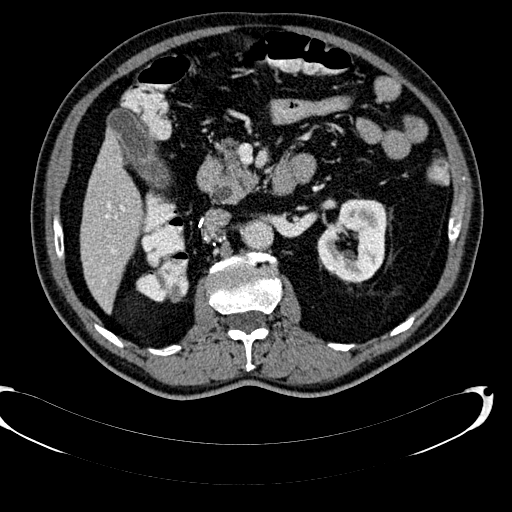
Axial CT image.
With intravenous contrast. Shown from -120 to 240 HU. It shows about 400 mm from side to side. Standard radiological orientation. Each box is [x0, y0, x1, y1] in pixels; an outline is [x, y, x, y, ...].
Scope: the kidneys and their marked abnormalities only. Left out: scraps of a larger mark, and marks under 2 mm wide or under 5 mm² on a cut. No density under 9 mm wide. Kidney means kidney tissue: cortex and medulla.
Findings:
The right kidney is absent. Left kidney tissue: outline [349, 200, 371, 200, 379, 202, 383, 205, 385, 213, 387, 214, 387, 228, 385, 229, 385, 248, 383, 264, 371, 278, 365, 280, 364, 282, 348, 282, 347, 280, 339, 278, 337, 275, 326, 269, 320, 260, 319, 251, 317, 250, 317, 242, 319, 241, 320, 237, 323, 235, 326, 229, 336, 224, 339, 219, 340, 209, 342, 208, 342, 205, 344, 202].
No lesion is recorded in the left kidney on this cut.